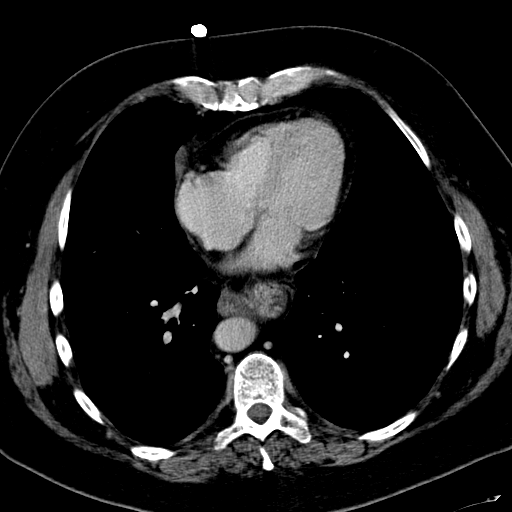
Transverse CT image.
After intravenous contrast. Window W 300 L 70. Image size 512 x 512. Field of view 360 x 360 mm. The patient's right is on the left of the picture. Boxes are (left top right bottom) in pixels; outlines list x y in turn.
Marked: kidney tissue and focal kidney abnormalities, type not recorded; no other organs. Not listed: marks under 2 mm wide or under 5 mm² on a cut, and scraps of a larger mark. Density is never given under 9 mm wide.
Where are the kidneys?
No kidney is on this slice, which lies roughly 9 cm above the level of the kidneys.
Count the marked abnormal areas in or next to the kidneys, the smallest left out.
None.